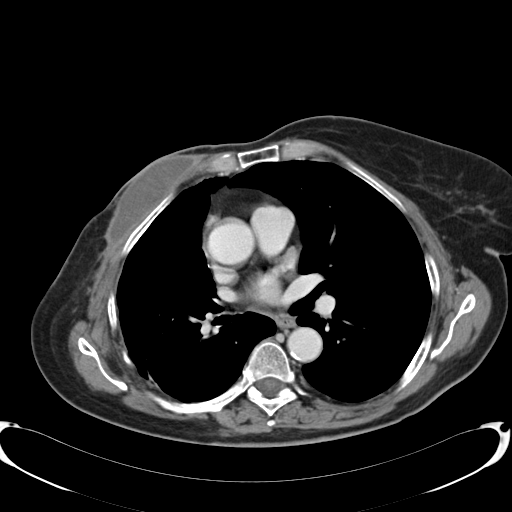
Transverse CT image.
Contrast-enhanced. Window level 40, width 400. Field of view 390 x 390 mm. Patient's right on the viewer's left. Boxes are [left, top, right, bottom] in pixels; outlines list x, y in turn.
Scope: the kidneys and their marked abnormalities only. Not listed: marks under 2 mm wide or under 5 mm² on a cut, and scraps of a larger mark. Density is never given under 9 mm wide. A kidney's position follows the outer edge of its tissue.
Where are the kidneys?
This slice is about 15 cm above the level of the kidney and shows no kidney.
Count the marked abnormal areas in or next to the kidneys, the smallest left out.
None.